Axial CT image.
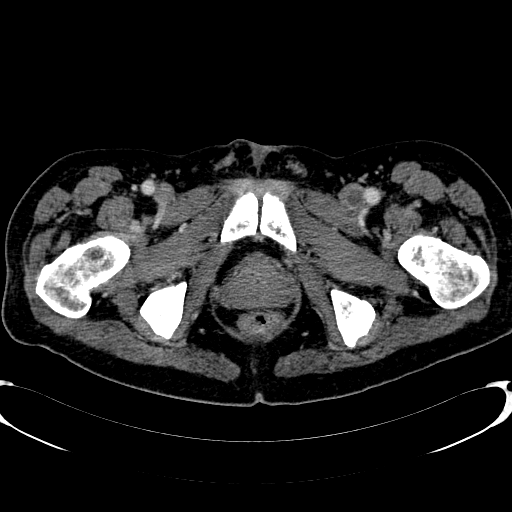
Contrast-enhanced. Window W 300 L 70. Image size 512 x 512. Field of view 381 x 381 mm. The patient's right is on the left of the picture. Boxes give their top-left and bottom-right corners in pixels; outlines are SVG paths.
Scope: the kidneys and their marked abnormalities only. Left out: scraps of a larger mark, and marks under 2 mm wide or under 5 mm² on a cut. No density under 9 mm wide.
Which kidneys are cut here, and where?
This slice is about 22 cm below the level of the kidneys and shows no kidney.
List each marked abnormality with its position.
None.